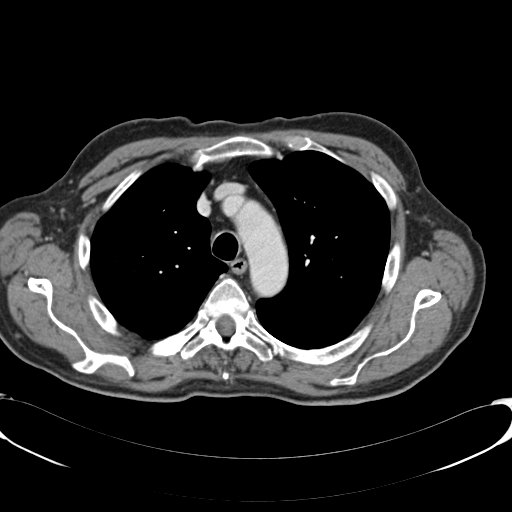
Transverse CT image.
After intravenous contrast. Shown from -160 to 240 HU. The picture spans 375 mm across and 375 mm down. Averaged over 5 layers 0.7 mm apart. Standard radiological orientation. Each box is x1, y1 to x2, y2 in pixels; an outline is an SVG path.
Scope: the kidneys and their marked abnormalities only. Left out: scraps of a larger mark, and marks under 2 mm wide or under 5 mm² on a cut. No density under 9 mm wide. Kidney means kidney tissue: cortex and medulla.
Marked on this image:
This slice is about 21 cm above the level of the kidneys and shows no kidney.